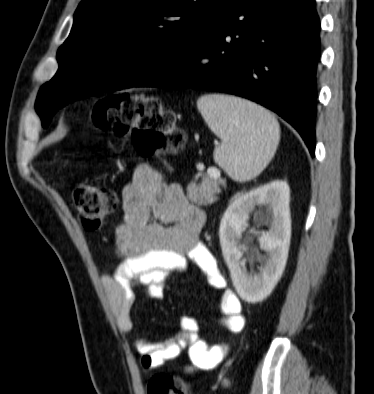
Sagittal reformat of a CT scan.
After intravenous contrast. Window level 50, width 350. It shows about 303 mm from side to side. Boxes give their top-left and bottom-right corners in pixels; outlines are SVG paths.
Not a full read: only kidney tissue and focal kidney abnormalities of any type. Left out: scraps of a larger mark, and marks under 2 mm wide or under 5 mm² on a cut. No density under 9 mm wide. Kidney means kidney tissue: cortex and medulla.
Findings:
Left kidney x1=217 y1=179 x2=293 y2=306.